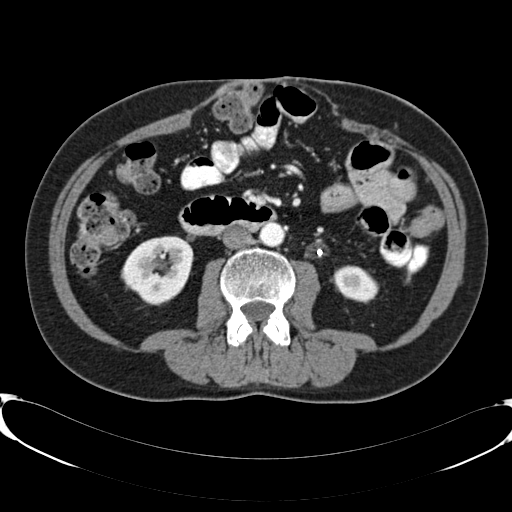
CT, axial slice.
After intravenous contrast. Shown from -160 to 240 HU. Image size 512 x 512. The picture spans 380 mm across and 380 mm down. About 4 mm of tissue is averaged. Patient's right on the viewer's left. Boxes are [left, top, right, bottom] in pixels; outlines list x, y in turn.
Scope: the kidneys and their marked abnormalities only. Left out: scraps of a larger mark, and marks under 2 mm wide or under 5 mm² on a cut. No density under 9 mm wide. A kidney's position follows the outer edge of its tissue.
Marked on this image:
Right kidney tissue: [121, 235, 196, 307], cut through its lower pole. Left kidney tissue: [332, 263, 379, 304], at the level of its lower pole.
No focal abnormality is marked in either kidney on this image.